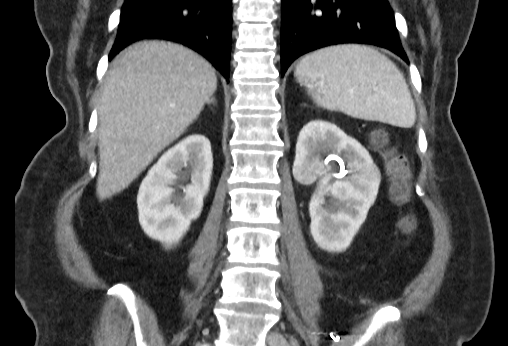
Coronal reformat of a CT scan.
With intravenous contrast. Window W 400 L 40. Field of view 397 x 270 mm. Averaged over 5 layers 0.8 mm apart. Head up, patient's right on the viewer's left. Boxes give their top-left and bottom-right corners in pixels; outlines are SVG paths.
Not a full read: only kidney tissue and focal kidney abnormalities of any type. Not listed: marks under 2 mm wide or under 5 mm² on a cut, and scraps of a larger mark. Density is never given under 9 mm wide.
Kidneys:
Right kidney x1=135 y1=131 x2=214 y2=247. The left renal parenchyma is at x1=291 y1=117 x2=382 y2=254.
No focal abnormality is recorded in either kidney on this cut.